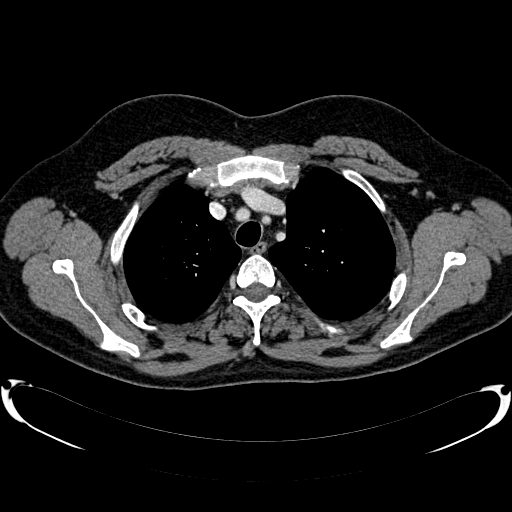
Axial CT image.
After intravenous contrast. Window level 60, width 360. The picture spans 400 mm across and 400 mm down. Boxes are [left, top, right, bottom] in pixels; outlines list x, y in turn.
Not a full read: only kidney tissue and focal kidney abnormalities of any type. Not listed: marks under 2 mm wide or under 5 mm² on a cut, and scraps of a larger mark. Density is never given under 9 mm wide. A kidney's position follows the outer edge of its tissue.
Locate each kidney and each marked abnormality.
This slice is about 23 cm above the level of the kidneys and shows no kidney.